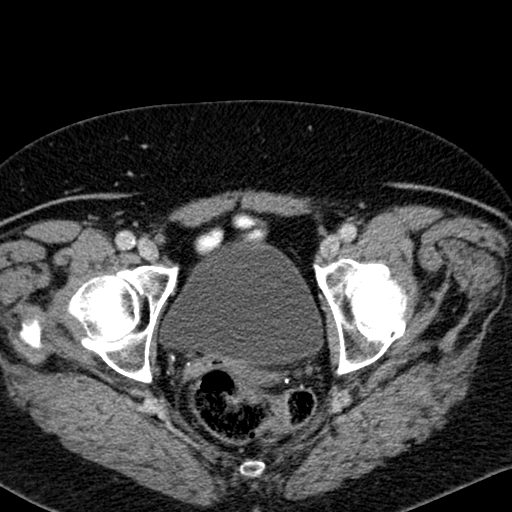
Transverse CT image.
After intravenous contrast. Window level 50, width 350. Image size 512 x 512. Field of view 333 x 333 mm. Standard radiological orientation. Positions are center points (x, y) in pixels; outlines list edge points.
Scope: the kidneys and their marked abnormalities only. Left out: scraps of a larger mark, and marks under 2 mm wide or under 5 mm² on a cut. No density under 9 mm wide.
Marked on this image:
No kidney is on this slice, which lies about 15 cm below the level of the kidneys.